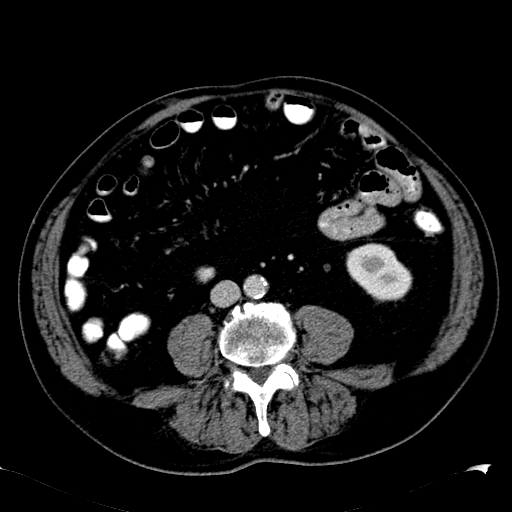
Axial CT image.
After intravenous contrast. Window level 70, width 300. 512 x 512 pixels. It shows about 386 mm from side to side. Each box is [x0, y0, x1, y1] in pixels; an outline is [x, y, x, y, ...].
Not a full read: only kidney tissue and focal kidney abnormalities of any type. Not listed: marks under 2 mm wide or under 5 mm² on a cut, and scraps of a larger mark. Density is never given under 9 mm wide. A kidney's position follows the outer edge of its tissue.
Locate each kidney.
The right kidney is not seen on this cut. The left renal parenchyma is at [344, 242, 415, 303], cut through its lower pole.
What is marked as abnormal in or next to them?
The left kidney shows no marked lesion here.